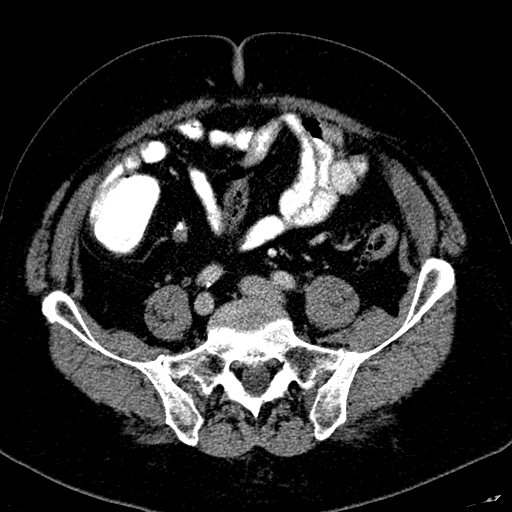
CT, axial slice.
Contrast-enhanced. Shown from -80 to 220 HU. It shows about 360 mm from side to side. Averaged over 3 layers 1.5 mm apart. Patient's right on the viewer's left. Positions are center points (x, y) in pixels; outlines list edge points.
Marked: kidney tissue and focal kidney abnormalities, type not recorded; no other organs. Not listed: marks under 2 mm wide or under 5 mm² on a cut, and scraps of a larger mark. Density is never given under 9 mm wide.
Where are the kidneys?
The slice lies below the level of the kidneys, by about 7 cm; no kidney tissue is cut.
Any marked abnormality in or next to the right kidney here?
No.
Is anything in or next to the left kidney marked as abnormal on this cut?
No.